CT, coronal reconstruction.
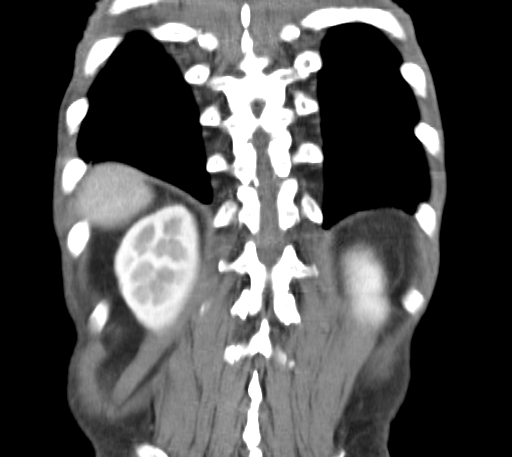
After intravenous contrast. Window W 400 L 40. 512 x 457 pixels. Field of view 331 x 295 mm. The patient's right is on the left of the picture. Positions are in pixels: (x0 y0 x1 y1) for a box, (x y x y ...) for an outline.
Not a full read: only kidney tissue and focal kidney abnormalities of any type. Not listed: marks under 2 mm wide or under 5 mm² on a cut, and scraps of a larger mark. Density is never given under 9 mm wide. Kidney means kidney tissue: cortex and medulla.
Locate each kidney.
Right kidney tissue: (113 202 201 332). Left kidney (347 251 388 320).
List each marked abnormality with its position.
No focal abnormality is marked in either kidney on this image.